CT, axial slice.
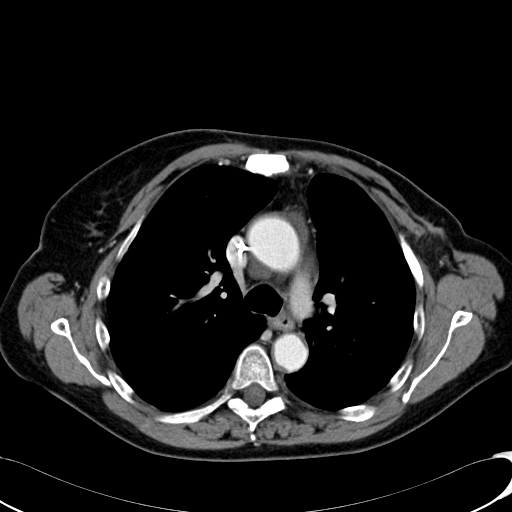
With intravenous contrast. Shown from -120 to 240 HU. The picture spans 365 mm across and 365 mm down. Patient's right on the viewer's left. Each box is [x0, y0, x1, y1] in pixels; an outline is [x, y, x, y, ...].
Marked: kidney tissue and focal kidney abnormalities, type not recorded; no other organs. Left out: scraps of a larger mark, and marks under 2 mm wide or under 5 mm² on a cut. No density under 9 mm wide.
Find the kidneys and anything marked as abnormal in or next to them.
No kidney is on this slice, which lies about 15 cm above the level of the kidneys.